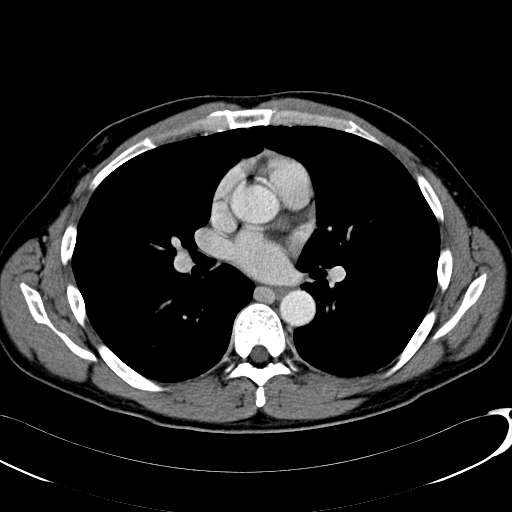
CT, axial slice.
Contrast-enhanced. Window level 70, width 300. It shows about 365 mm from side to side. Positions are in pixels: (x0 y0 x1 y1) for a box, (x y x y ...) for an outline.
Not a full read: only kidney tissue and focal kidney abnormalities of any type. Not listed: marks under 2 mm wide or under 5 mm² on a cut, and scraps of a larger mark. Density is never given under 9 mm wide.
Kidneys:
This slice is roughly 14 cm above the level of the kidneys and shows no kidney.